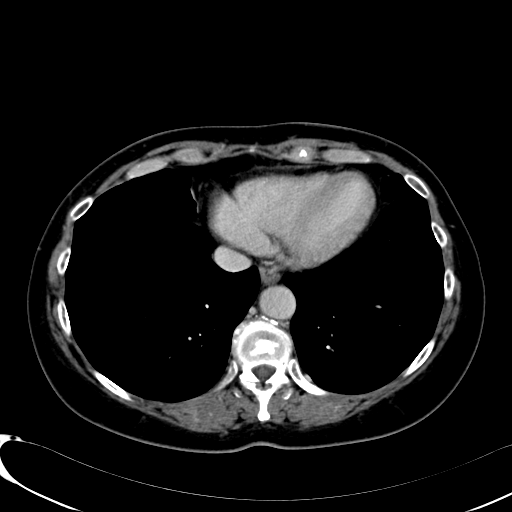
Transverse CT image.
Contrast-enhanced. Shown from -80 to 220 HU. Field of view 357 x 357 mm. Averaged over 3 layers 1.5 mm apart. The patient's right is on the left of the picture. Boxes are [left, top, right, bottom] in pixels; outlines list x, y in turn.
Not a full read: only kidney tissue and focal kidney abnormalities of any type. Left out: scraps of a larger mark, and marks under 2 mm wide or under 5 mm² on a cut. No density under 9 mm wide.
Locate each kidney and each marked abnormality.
No kidney is on this slice, which lies roughly 6 cm above the level of the kidneys.